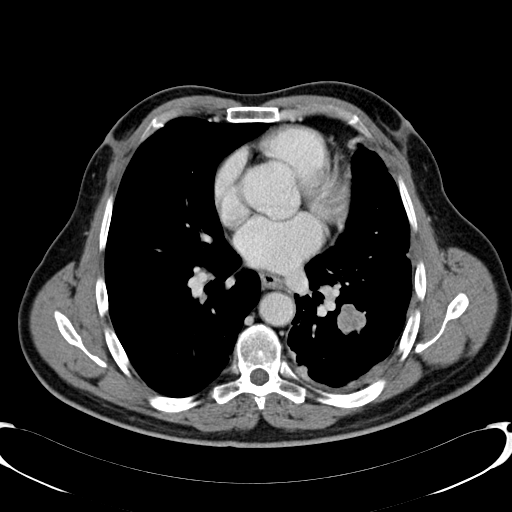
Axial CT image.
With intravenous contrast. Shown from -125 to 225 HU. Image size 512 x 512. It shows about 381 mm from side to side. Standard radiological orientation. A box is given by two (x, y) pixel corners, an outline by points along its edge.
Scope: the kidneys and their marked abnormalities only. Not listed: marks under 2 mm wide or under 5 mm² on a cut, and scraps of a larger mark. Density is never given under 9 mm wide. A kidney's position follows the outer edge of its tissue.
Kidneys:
No kidney is on this slice, which lies about 14 cm above the level of the kidneys.